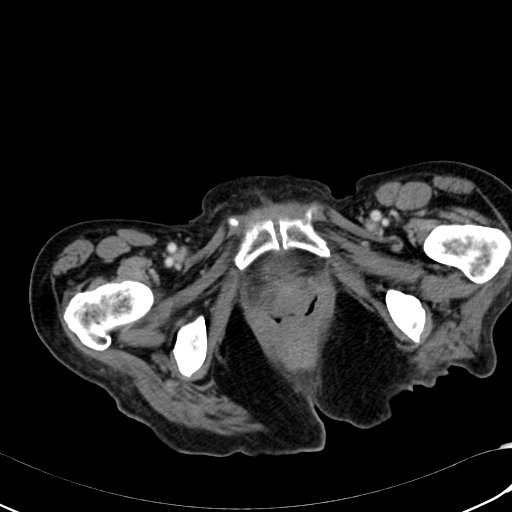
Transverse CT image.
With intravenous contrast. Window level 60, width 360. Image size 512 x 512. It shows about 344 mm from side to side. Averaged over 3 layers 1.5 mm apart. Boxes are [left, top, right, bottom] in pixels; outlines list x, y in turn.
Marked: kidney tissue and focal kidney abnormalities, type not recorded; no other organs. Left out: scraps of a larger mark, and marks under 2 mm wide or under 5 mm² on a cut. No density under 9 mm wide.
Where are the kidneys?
This slice is roughly 19 cm below the level of the kidneys and shows no kidney.
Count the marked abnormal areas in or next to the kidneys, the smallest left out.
None.